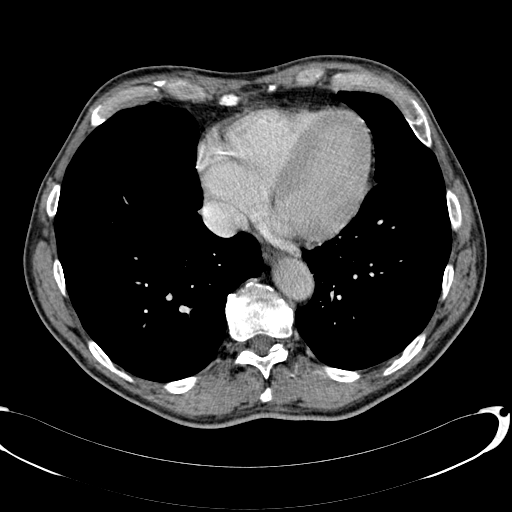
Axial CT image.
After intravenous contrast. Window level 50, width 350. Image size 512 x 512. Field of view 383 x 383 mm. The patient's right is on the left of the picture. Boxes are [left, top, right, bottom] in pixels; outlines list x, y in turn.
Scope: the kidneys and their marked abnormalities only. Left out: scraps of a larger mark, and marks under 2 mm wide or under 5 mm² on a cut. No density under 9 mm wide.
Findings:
This slice is about 8 cm above the level of the kidneys and shows no kidney.